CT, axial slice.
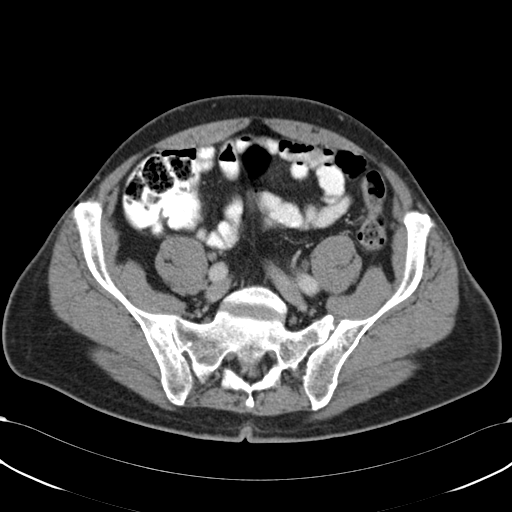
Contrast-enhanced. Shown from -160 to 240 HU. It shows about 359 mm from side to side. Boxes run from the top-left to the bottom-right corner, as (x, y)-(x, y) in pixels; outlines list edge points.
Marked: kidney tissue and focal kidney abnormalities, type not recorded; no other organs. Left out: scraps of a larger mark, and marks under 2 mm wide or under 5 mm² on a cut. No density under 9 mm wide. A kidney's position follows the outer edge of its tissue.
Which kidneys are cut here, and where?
No kidney is on this slice, which lies roughly 6 cm below the level of the kidneys.
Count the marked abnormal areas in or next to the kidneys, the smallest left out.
None.